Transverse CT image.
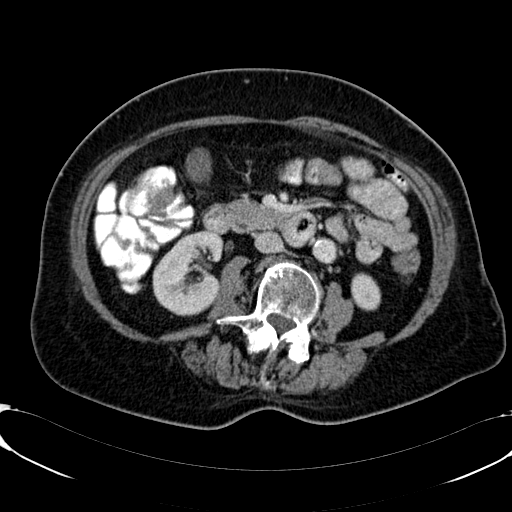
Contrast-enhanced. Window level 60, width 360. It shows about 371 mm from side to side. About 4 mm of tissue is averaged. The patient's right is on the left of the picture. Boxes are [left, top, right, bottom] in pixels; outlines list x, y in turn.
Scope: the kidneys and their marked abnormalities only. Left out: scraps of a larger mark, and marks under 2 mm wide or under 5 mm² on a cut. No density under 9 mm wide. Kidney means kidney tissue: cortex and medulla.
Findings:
Right kidney tissue: outline [199, 232, 215, 233, 222, 238, 222, 256, 221, 259, 214, 263, 210, 260, 211, 252, 204, 246, 201, 247, 199, 249, 199, 254, 197, 257, 188, 265, 188, 275, 186, 276, 186, 287, 184, 289, 187, 291, 189, 290, 194, 287, 203, 277, 213, 276, 219, 282, 218, 295, 213, 303, 206, 310, 203, 310, 195, 315, 178, 315, 166, 310, 157, 301, 154, 295, 152, 278, 155, 266, 157, 262, 182, 237, 188, 234, 194, 234]. Left kidney tissue: outline [359, 273, 366, 273, 371, 276, 375, 280, 381, 291, 380, 306, 376, 310, 363, 311, 356, 305, 353, 300, 351, 292, 351, 282, 354, 277], cut through its lower pole.
No abnormality is recorded in either kidney on this cut.